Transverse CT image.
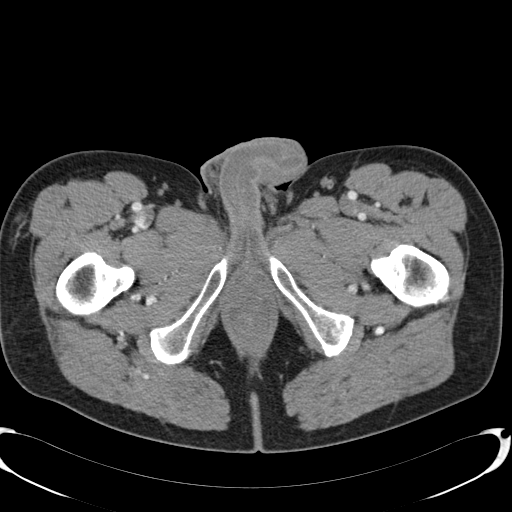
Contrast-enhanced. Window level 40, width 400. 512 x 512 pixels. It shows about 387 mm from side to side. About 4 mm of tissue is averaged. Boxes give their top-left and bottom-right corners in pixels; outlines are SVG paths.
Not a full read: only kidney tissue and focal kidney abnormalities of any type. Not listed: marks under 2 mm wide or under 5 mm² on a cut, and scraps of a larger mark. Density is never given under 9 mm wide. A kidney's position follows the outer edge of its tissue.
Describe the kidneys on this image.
No kidney is on this slice, which lies about 28 cm below the level of the kidney.